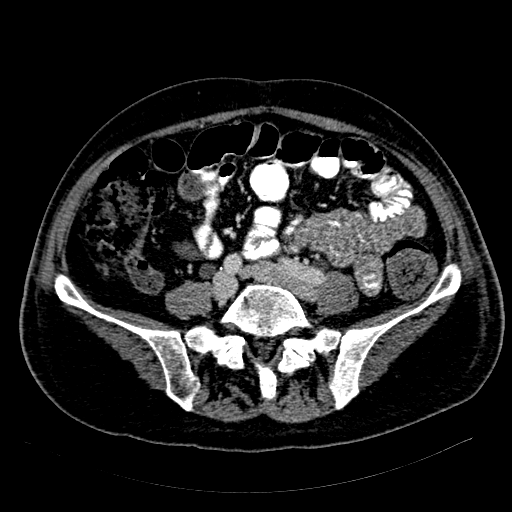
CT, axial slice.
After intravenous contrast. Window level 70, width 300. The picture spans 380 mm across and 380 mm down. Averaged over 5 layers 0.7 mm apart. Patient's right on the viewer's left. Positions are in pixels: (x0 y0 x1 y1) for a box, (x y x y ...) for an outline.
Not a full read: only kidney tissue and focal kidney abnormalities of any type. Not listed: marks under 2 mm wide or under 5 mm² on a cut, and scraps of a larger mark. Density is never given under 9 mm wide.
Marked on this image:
This slice is roughly 3 cm below the level of the kidneys and shows no kidney.